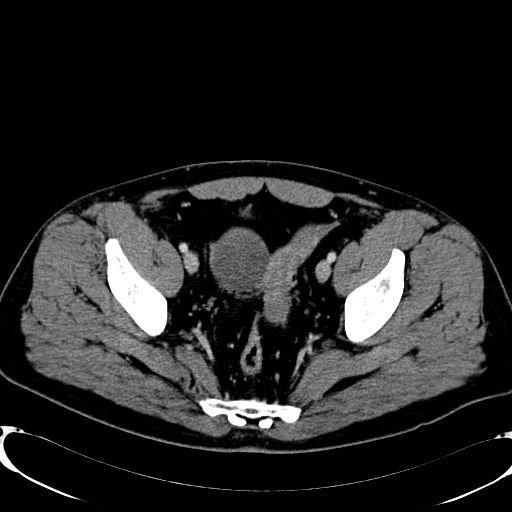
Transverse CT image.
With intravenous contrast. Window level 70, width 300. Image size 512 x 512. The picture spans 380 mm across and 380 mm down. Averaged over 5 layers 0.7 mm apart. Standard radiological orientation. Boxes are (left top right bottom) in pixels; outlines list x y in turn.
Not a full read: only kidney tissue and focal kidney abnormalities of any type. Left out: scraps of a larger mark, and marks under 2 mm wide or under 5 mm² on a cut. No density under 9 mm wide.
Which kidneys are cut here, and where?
No kidney is on this slice, which lies roughly 18 cm below the level of the kidneys.
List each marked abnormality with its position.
None.